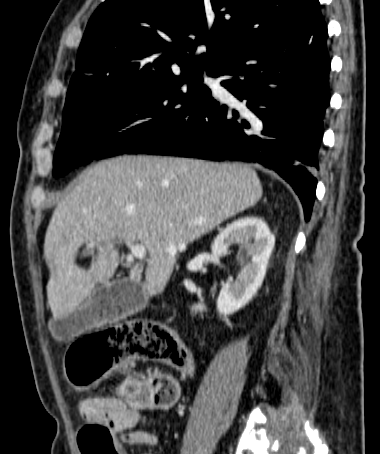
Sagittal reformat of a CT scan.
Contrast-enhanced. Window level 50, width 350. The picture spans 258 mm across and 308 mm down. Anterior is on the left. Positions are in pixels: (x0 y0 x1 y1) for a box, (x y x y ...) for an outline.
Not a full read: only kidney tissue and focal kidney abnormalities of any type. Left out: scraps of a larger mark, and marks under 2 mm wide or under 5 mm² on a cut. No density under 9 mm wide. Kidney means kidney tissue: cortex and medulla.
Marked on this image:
The right renal parenchyma is at (203 213 276 316).
No abnormality is recorded in the right kidney on this cut.